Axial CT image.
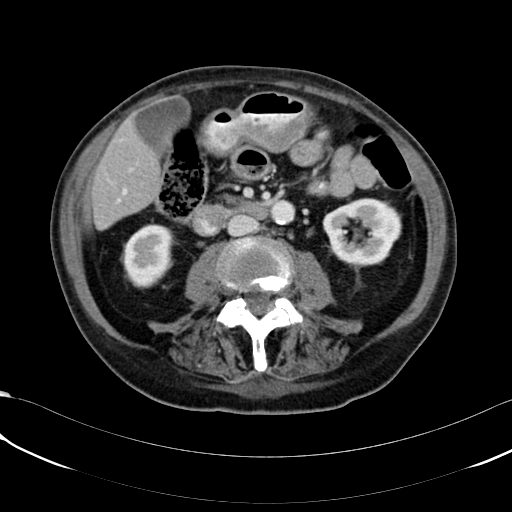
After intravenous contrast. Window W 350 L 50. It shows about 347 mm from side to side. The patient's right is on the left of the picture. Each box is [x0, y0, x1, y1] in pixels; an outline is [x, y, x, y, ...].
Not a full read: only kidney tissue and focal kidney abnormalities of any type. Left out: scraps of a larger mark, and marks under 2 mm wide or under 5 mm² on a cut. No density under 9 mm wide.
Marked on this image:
Right kidney tissue: [122, 222, 175, 288], at the level of its lower third. Left kidney [321, 197, 403, 268].
No focal abnormality is marked in either kidney on this image.